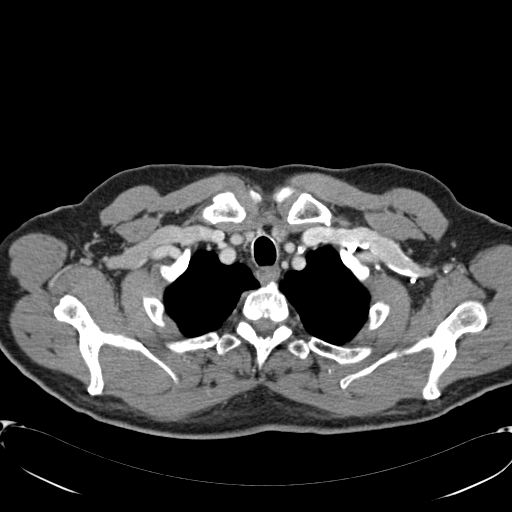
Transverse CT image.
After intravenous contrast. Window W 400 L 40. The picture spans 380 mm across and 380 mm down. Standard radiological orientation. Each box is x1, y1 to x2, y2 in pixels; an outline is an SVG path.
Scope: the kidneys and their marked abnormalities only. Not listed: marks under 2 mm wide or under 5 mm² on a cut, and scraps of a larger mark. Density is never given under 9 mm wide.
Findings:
The slice lies above the level of the kidney, by roughly 24 cm; no kidney tissue is cut.